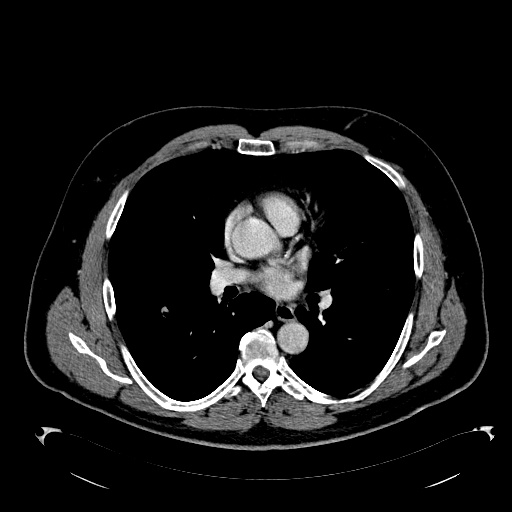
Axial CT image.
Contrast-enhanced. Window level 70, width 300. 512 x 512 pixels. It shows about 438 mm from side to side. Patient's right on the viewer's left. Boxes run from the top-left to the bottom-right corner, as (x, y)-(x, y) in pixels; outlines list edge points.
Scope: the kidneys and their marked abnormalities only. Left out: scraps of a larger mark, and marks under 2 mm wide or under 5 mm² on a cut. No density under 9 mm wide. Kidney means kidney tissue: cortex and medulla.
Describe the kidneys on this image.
This slice is about 15 cm above the level of the kidneys and shows no kidney.